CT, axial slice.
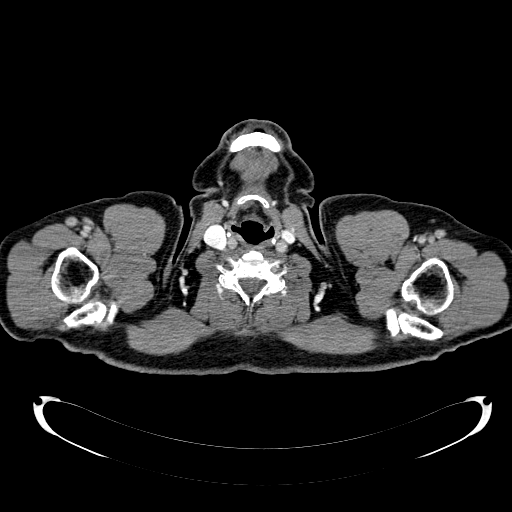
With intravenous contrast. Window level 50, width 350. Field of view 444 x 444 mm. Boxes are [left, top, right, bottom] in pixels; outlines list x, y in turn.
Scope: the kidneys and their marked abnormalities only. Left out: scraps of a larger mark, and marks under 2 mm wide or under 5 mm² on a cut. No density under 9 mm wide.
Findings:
The slice lies above the level of the kidneys, by about 33 cm; no kidney tissue is cut.